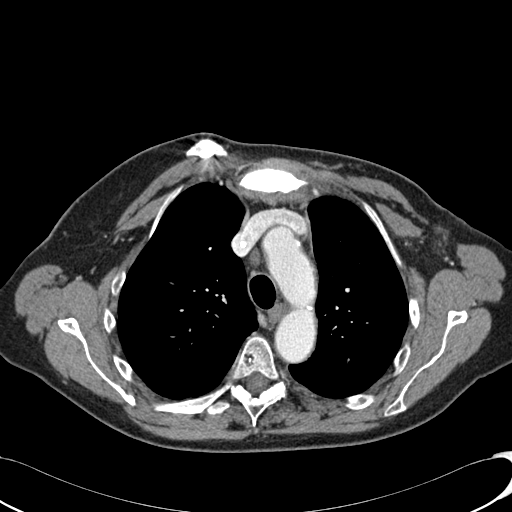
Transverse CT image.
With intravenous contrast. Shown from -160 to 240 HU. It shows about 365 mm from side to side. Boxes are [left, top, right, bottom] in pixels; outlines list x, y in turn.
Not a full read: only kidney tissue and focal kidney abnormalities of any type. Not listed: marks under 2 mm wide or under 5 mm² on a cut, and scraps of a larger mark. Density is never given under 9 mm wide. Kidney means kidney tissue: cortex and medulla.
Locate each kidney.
The slice lies above the level of the kidneys, by about 17 cm; no kidney tissue is cut.
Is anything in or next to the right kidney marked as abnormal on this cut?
No.
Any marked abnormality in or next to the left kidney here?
No.